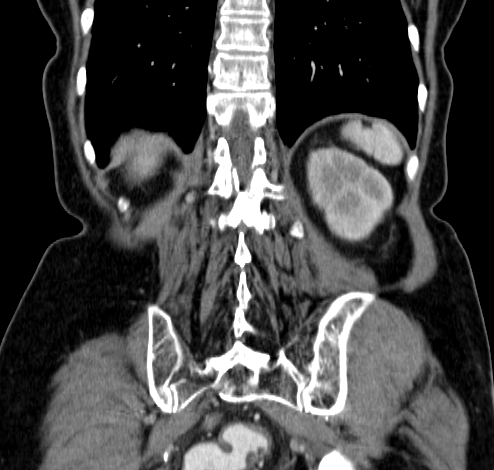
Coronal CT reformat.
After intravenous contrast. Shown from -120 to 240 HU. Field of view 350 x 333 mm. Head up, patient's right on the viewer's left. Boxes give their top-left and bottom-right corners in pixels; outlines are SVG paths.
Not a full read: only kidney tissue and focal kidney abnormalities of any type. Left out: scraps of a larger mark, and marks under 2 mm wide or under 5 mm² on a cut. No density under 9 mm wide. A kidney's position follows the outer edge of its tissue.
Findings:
No right kidney on this image. Left kidney x1=306 y1=144 x2=394 y2=243.
No abnormality is recorded in the left kidney on this cut.